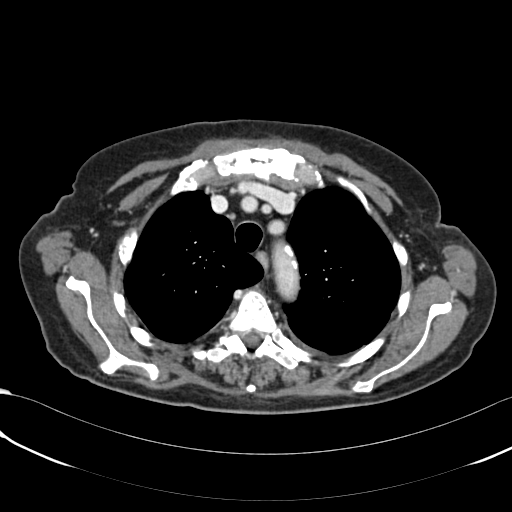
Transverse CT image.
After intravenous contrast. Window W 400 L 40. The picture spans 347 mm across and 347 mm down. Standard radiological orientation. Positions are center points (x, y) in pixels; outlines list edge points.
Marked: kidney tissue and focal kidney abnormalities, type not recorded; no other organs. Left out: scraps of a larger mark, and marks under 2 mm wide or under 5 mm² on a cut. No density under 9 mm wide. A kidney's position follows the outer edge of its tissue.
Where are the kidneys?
The slice lies above the level of the kidneys, by about 17 cm; no kidney tissue is cut.
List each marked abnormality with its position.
None.